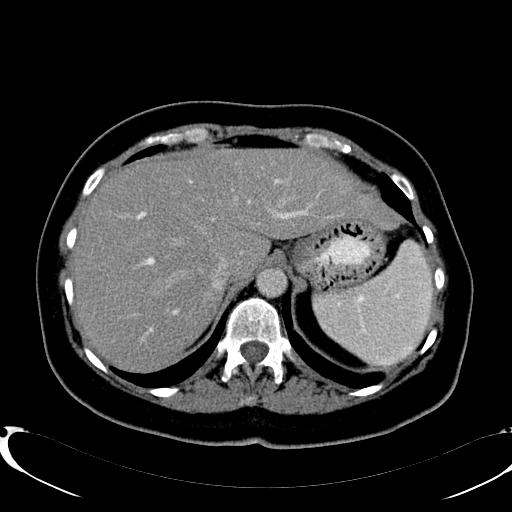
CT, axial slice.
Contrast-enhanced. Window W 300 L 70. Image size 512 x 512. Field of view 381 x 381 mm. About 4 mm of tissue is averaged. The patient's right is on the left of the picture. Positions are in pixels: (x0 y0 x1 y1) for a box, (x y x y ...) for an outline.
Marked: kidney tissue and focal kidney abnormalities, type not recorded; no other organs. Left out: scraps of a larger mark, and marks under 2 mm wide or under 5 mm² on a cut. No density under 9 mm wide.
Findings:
No kidney is on this slice, which lies less than 3 cm above the level of the kidneys.